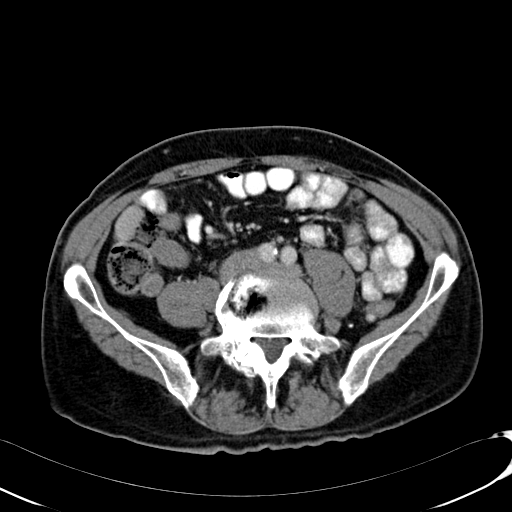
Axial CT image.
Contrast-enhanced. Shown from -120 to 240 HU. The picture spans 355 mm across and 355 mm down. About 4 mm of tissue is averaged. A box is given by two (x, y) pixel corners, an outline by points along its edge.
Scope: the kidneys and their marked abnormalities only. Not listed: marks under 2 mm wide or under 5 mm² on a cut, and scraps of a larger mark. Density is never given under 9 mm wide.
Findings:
This slice is about 4 cm below the level of the kidneys and shows no kidney.